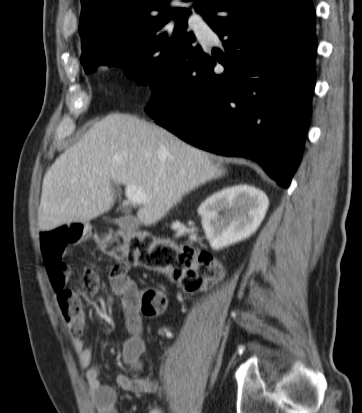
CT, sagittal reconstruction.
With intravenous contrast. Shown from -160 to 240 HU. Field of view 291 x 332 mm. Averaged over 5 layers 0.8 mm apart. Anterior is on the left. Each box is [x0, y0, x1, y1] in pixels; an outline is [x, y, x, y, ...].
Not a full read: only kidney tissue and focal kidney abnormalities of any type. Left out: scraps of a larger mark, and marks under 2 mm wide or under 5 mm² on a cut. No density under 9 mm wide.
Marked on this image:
Right kidney [196, 183, 270, 252].
No focal abnormality is recorded in the right kidney on this cut.